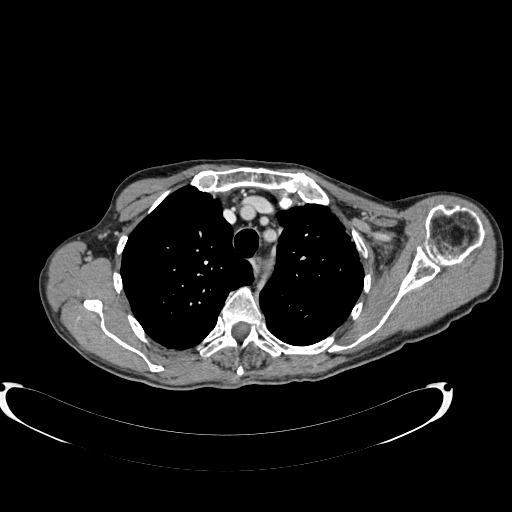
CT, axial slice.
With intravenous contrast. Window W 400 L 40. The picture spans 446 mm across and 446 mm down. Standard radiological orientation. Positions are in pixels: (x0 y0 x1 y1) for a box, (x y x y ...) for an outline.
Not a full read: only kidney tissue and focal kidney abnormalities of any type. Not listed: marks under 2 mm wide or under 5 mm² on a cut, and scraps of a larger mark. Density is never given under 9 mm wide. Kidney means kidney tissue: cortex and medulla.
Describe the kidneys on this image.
No kidney is on this slice, which lies about 23 cm above the level of the kidneys.